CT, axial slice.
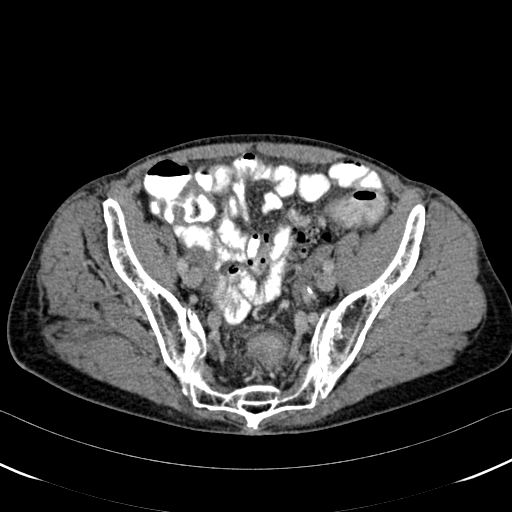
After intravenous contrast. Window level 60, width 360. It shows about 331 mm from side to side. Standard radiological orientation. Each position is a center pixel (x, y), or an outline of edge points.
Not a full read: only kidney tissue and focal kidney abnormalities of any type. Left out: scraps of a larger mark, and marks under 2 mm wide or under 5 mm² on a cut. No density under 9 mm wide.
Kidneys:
The slice lies below the level of the kidneys, by roughly 5 cm; no kidney tissue is cut.